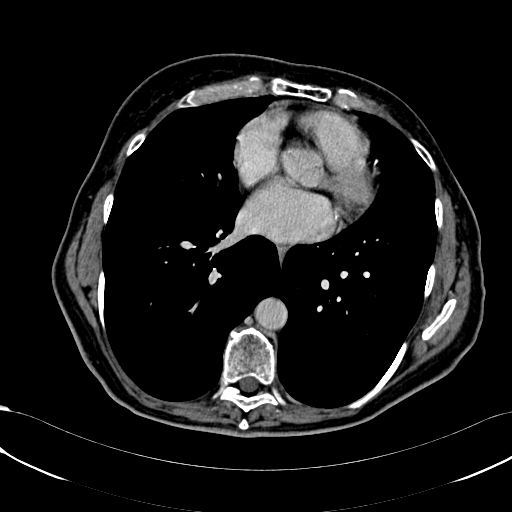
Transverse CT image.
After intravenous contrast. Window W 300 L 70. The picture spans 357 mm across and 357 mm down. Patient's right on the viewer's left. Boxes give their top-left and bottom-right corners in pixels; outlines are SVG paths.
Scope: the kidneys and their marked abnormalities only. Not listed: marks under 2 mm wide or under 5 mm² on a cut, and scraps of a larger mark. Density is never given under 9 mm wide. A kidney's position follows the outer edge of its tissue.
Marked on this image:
No kidney is on this slice, which lies about 13 cm above the level of the kidneys.